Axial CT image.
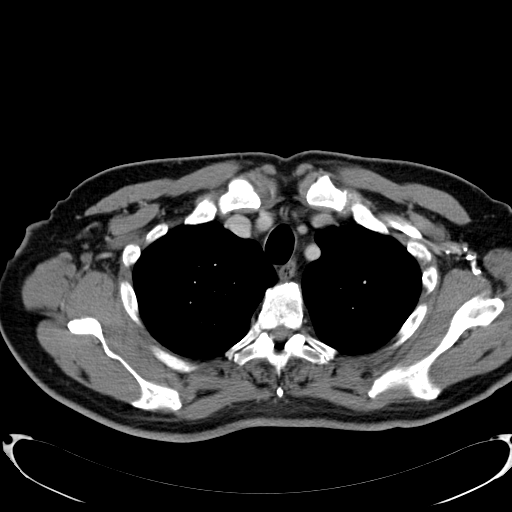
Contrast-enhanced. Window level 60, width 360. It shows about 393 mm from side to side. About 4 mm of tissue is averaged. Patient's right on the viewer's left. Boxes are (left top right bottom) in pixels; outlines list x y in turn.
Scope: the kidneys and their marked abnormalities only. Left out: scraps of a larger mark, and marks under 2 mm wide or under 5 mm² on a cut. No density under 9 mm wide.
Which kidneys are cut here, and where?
No kidney is on this slice, which lies roughly 25 cm above the level of the kidneys.
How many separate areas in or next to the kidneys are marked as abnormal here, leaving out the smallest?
None.